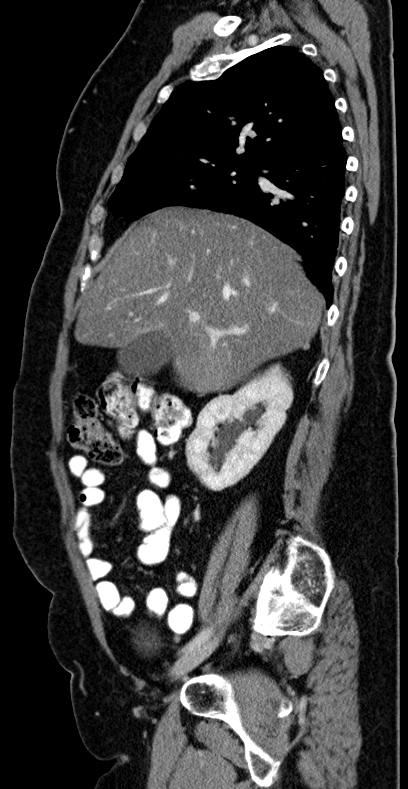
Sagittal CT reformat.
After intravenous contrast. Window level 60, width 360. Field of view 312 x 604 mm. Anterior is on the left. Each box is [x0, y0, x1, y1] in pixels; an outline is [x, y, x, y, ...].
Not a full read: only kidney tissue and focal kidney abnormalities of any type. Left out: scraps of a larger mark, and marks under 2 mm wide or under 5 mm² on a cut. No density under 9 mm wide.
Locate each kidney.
Right kidney tissue: [184, 366, 295, 493].
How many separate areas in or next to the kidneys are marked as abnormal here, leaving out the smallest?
None.
The right kidney shows no marked focal lesion here.